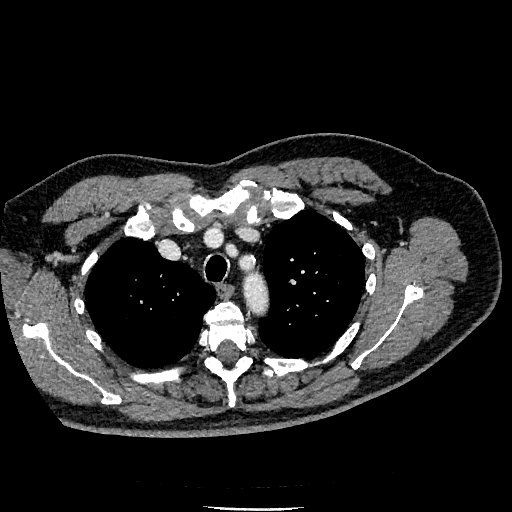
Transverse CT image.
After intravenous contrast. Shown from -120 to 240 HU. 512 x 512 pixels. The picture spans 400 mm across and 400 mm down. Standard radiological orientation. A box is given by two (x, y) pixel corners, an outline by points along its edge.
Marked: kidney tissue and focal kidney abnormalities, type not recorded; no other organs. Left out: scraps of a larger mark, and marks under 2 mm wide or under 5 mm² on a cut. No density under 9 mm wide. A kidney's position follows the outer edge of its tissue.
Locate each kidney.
No kidney is on this slice, which lies roughly 19 cm above the level of the kidney.
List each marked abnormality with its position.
None.